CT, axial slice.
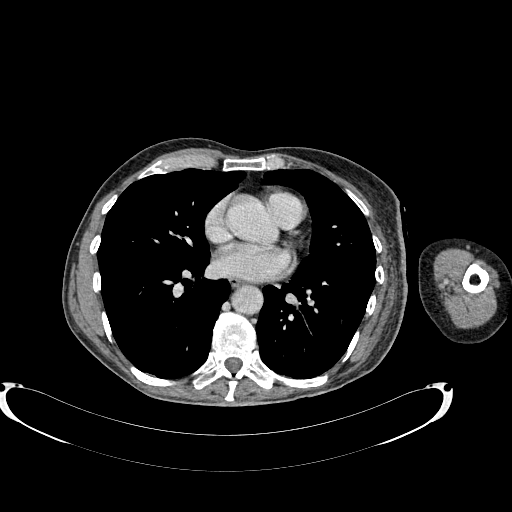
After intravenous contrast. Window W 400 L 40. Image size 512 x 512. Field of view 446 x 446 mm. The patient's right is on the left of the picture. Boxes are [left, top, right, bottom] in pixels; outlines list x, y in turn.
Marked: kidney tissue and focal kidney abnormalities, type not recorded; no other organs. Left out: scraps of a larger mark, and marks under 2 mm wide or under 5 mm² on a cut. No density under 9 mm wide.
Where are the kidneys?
This slice is about 12 cm above the level of the kidneys and shows no kidney.
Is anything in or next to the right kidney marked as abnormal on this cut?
No.
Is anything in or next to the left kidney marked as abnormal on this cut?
No.